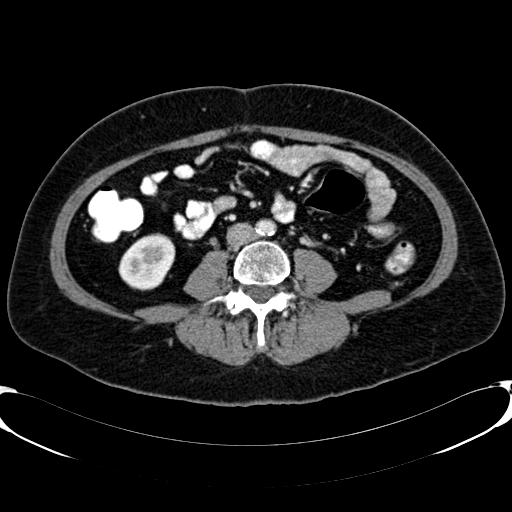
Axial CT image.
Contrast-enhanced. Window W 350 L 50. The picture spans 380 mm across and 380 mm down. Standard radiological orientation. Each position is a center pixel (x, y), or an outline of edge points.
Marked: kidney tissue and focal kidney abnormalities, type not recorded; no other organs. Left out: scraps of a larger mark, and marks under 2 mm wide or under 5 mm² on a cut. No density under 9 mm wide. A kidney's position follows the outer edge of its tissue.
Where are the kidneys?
Right kidney tissue: outline (153, 234) (164, 234) (173, 241) (175, 250) (174, 260) (168, 270) (165, 279) (160, 285) (150, 290) (133, 289) (122, 280) (118, 270) (118, 264) (123, 255) (134, 243), cut through its lower pole. The left kidney is not seen on this cut.
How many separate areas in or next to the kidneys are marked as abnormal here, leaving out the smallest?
None.
The right kidney shows no marked lesion here.